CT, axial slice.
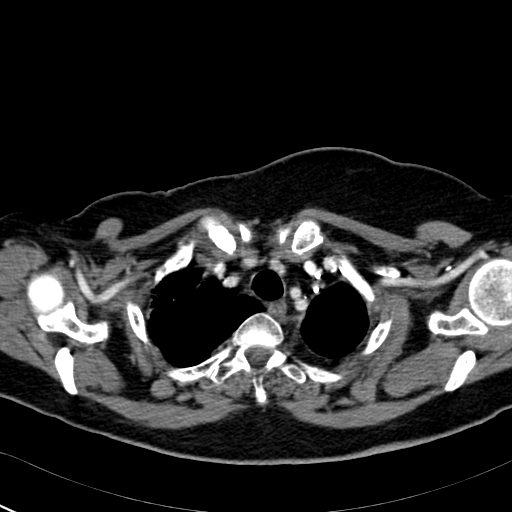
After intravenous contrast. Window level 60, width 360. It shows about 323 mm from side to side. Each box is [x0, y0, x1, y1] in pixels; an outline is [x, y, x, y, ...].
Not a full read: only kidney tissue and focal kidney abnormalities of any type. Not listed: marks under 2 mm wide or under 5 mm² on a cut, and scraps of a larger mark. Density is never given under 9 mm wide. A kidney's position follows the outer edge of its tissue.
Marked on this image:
The slice lies above the level of the kidneys, by roughly 24 cm; no kidney tissue is cut.